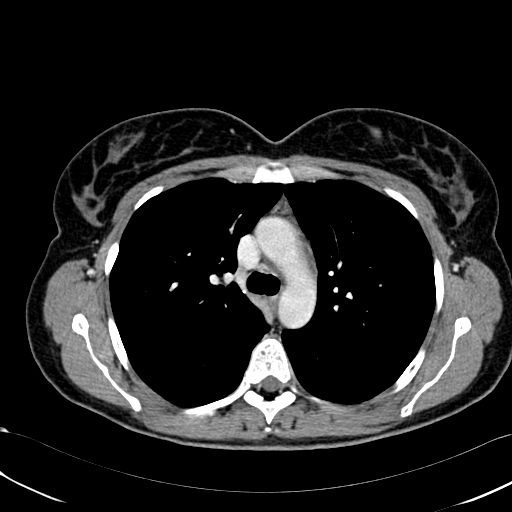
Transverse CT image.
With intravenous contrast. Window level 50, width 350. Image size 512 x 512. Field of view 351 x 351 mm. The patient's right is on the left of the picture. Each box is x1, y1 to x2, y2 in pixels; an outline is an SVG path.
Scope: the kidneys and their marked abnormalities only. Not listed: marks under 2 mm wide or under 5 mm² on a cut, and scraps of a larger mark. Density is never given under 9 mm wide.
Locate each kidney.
This slice is roughly 15 cm above the level of the kidneys and shows no kidney.
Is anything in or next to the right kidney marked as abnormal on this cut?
No.
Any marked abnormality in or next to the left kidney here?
No.